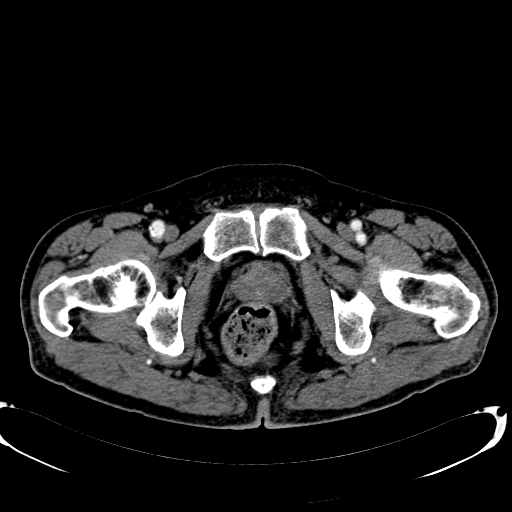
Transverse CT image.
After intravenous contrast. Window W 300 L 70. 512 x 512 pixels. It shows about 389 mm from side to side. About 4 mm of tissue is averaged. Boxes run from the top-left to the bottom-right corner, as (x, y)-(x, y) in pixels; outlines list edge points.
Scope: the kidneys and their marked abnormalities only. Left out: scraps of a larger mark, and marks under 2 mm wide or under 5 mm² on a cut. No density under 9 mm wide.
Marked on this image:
No kidney is on this slice, which lies about 19 cm below the level of the kidney.